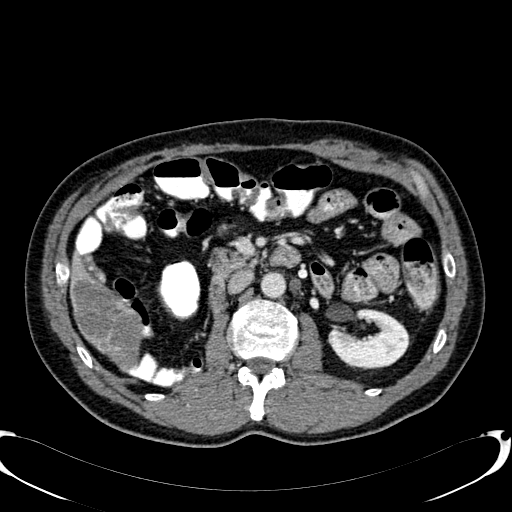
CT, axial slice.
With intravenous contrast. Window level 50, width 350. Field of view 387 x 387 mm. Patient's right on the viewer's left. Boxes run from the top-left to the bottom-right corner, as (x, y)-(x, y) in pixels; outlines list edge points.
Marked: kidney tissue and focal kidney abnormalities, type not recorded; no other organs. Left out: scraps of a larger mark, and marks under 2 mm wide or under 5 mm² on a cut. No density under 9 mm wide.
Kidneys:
The right kidney is absent. Left kidney tissue: outline (360, 310) (384, 312) (385, 314) (392, 316) (399, 323) (404, 325) (409, 336) (409, 345) (404, 355) (400, 359) (395, 361) (393, 364) (383, 366) (382, 368) (360, 368) (359, 366) (353, 366) (345, 363) (343, 360) (341, 360) (341, 358) (335, 352) (335, 350) (332, 348) (331, 344) (329, 343) (329, 333) (333, 328) (339, 329) (350, 336) (355, 336) (357, 339) (361, 340) (367, 339) (368, 337) (375, 337) (378, 335) (378, 333) (381, 331) (380, 329) (371, 321) (359, 318).
Lesion of the left kidney, at (399, 337)-(406, 342); smaller than 5 mm in this plane.